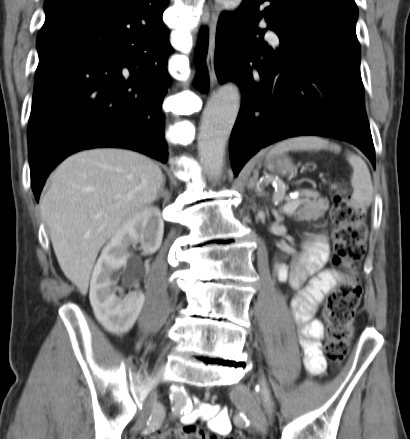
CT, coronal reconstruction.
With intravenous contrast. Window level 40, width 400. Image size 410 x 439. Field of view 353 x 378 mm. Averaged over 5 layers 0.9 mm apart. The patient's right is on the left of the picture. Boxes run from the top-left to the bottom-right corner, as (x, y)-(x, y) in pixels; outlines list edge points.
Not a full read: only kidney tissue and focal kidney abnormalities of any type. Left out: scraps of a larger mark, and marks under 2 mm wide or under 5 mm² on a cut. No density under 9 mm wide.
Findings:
Right kidney (88, 205)-(166, 338). No left kidney on this image.